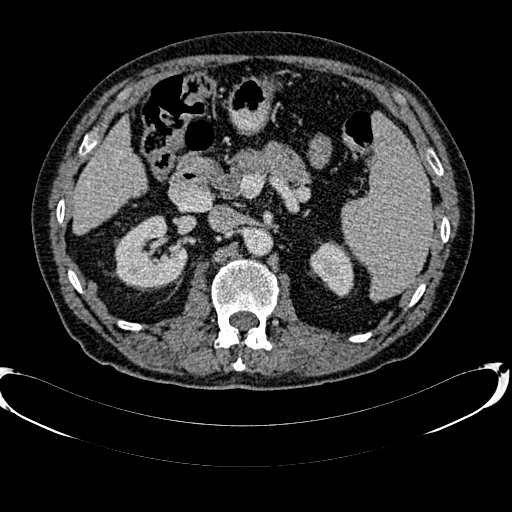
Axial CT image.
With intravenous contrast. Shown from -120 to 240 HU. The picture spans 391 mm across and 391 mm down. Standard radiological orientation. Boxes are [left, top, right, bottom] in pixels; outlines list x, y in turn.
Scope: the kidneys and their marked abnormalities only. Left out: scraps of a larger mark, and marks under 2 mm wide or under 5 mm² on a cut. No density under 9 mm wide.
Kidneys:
The right renal parenchyma is at [115, 214, 189, 291]. Left kidney [308, 240, 356, 298], at the level of its upper third.
No focal abnormality is marked in either kidney on this image.